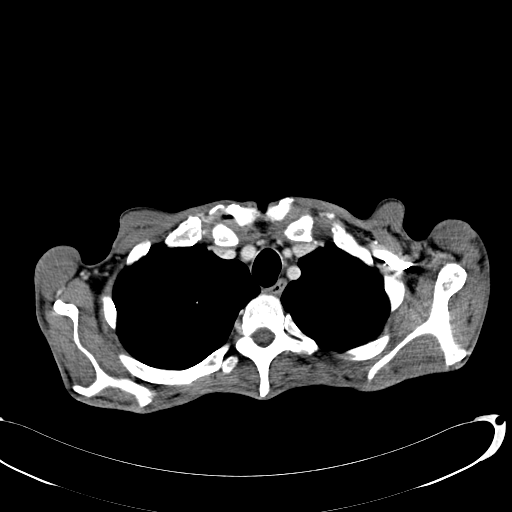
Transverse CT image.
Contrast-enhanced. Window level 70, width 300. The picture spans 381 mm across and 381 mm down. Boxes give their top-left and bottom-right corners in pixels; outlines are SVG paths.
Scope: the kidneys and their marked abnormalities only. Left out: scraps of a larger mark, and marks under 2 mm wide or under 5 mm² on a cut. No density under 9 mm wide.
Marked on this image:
The slice lies above the level of the kidney, by about 29 cm; no kidney tissue is cut.